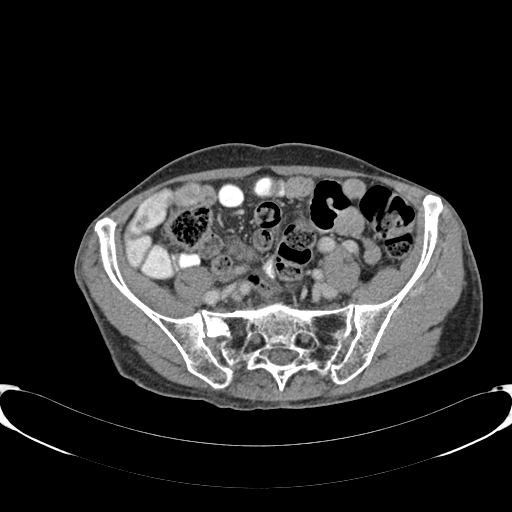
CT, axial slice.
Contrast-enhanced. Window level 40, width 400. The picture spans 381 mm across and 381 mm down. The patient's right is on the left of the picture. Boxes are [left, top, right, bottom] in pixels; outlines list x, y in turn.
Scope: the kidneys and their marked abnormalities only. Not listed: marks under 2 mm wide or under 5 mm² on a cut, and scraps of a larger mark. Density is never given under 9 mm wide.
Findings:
No kidney is on this slice, which lies roughly 5 cm below the level of the kidneys.